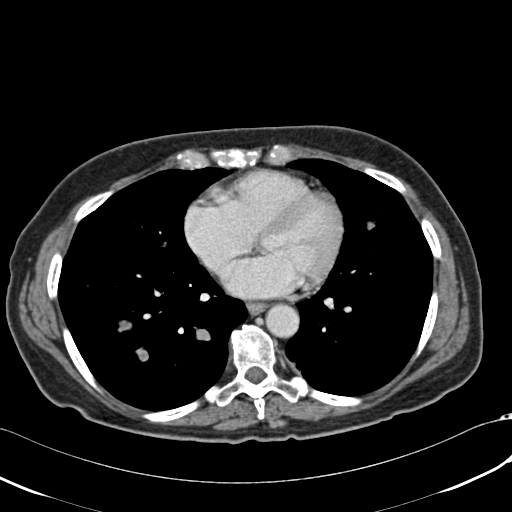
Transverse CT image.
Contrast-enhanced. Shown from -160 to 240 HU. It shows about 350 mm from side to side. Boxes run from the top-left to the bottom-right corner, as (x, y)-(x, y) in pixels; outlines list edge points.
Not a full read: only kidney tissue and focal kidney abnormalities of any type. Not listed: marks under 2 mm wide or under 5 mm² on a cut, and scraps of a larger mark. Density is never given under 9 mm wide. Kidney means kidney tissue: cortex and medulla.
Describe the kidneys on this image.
The slice lies above the level of the kidneys, by roughly 10 cm; no kidney tissue is cut.